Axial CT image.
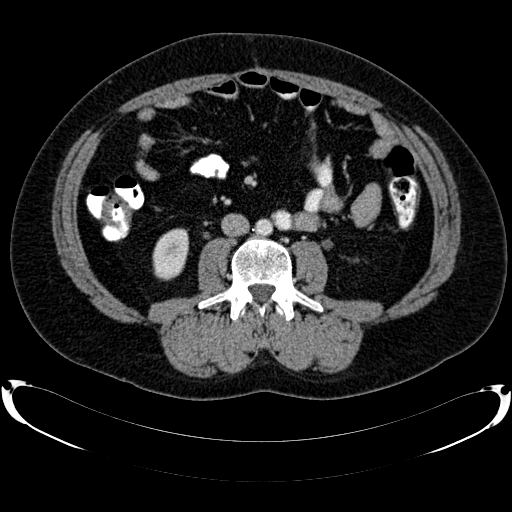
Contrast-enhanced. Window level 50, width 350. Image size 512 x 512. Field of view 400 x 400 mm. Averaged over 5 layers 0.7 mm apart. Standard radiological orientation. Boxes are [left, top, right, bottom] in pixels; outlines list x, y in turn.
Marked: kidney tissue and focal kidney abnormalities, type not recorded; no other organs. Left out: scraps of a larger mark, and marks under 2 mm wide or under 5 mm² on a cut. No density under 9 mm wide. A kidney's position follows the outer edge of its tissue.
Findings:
Right kidney [152, 227, 190, 281]; the slice crosses its lower pole. The left kidney ends at about this level.
No focal abnormality is marked in the right kidney on this image.